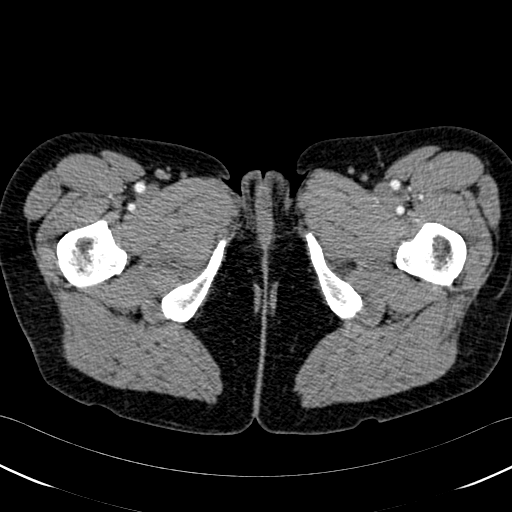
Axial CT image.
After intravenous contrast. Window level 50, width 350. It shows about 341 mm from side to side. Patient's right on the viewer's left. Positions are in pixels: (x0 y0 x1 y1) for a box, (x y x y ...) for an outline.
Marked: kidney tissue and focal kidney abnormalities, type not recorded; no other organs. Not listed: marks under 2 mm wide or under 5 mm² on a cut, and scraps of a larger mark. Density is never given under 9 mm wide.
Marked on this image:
The slice lies below the level of the kidneys, by about 24 cm; no kidney tissue is cut.